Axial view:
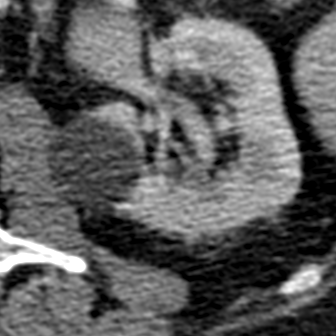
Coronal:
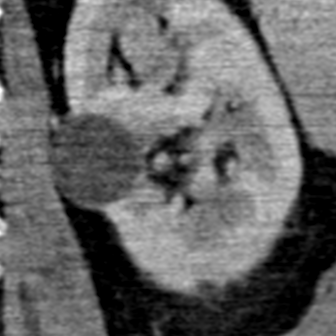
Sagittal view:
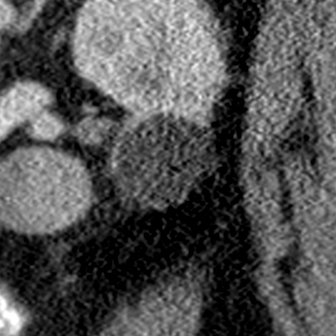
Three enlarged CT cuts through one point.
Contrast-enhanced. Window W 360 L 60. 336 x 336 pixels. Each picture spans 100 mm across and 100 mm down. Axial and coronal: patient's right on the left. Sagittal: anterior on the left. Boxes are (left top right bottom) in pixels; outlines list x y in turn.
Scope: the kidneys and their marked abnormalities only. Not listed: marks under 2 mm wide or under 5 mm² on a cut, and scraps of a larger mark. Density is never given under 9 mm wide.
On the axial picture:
Left kidney tissue: outline (185 15 206 15 215 19 233 22 256 37 275 65 280 89 286 103 290 127 300 157 301 181 293 199 268 220 260 222 245 231 223 236 169 235 160 231 154 231 126 214 115 212 115 206 129 195 134 186 139 171 139 153 132 137 119 122 96 113 97 109 110 104 131 105 148 127 154 163 165 174 174 179 198 182 210 174 222 174 231 167 231 157 235 151 236 142 236 99 234 97 231 98 214 81 208 78 191 77 176 65 171 29 174 23), cut through its middle third.
- 30 x 28 mm abnormality of the left kidney, medial part, at (45 111 142 210); attenuation near -20 HU, hypodense to the adjacent parenchyma (90 HU).
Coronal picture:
Left kidney tissue: outline (78 0 217 0 244 28 258 50 279 89 282 101 289 113 296 147 300 156 301 176 298 186 298 197 287 221 268 255 251 273 221 288 205 289 193 293 180 292 169 288 149 277 138 266 126 249 115 226 97 211 97 207 106 206 124 197 138 185 141 177 139 167 141 152 126 127 121 123 102 115 75 113 71 110 67 83 67 49 69 30) (cut off by the picture's edge).
30 x 27 mm abnormality of the left kidney, medial middle third, at (41 111 143 209).
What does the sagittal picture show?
Left kidney tissue: outline (89 0 197 0 199 2 216 26 221 46 221 57 225 64 225 77 207 117 210 142 204 142 200 128 196 124 173 114 158 114 127 125 129 110 103 94 94 85 85 81 77 74 73 61 73 30) (cut off by the picture's edge).
Abnormality of the left kidney, 32 x 27 mm, at (111 111 210 208).
The abnormality at (45 111 142 210) (axial), (41 111 143 209) (coronal) and (111 111 210 208) (sagittal) is one and the same: left kidney, medial middle third, 29 mm wide, 28 mm deep and 28 mm tall on these cuts.